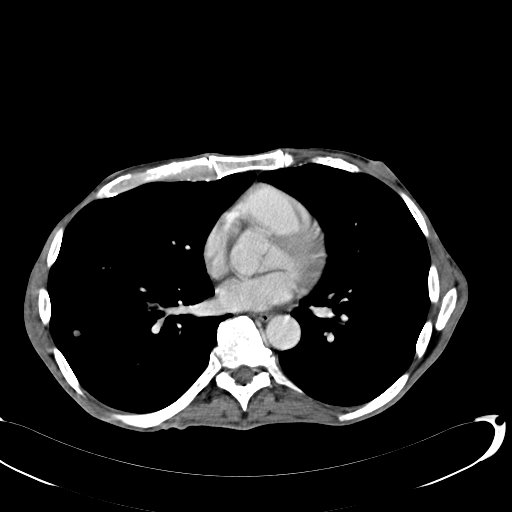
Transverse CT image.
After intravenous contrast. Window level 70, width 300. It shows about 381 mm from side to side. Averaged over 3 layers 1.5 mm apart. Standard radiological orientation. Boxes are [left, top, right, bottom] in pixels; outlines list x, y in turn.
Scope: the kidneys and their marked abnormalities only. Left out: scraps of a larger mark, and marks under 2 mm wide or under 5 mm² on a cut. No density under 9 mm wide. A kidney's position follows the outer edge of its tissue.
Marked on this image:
The slice lies above the level of the kidney, by about 16 cm; no kidney tissue is cut.